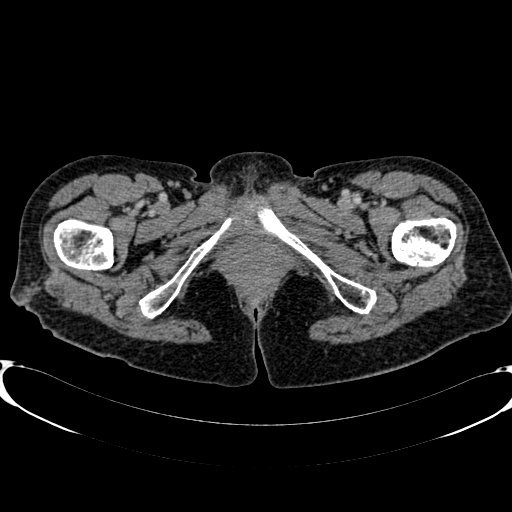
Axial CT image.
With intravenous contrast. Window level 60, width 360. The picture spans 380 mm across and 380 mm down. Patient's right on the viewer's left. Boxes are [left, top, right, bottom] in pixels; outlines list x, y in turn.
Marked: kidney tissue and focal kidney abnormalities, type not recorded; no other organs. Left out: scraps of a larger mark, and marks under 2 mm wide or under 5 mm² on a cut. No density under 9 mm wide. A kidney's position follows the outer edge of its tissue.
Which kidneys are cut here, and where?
No kidney is on this slice, which lies about 20 cm below the level of the kidneys.
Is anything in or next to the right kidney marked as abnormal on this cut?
No.
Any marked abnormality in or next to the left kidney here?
No.